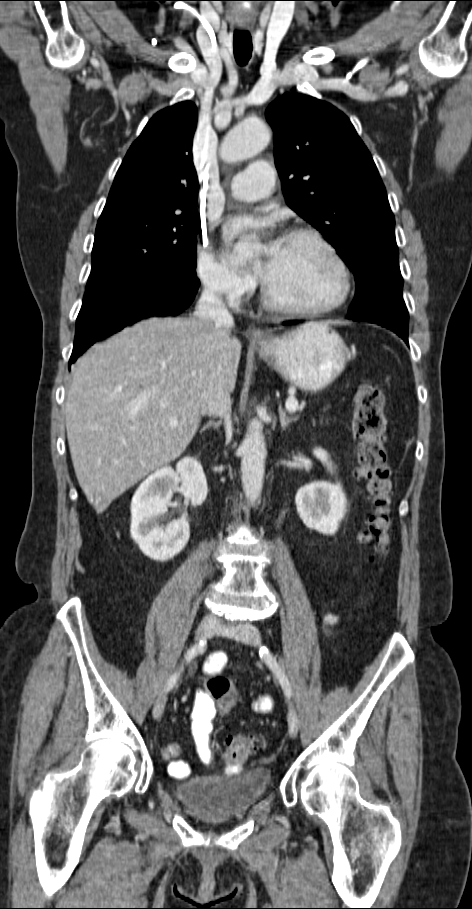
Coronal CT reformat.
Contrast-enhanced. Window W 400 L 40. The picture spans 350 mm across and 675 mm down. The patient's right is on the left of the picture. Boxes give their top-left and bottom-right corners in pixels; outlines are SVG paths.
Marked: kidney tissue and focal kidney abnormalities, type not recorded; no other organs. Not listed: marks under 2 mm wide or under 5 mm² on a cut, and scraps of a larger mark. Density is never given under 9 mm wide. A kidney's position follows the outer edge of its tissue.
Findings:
The right renal parenchyma is at x1=128 y1=455 x2=210 y2=564. The left renal parenchyma is at x1=294 y1=445 x2=349 y2=538.
No focal abnormality is marked in either kidney on this image.